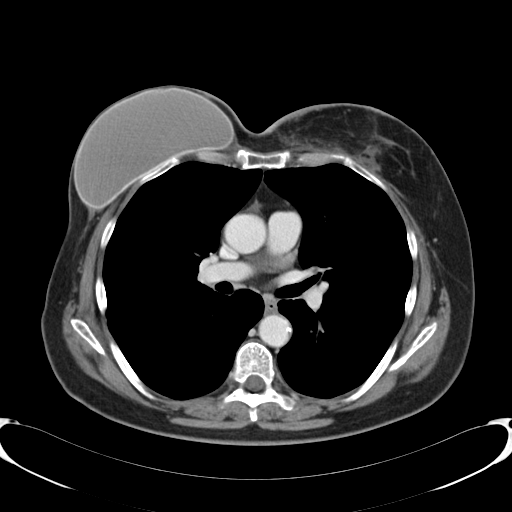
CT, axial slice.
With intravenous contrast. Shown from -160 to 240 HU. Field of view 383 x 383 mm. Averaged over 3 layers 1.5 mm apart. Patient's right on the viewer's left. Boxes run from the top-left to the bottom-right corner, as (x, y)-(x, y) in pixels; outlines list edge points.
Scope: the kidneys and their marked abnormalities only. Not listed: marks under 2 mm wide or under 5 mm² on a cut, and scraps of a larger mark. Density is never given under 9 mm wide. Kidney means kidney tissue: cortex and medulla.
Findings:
This slice is roughly 14 cm above the level of the kidneys and shows no kidney.